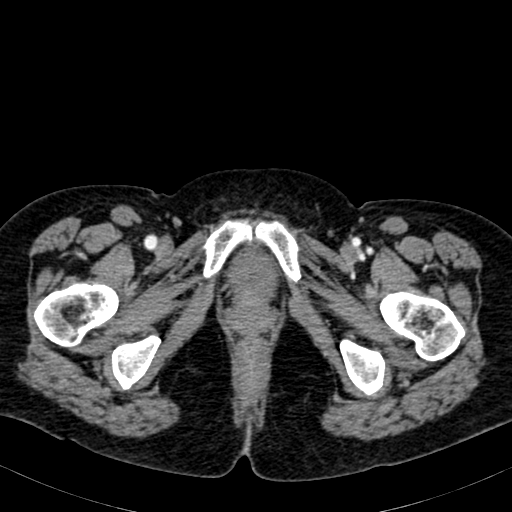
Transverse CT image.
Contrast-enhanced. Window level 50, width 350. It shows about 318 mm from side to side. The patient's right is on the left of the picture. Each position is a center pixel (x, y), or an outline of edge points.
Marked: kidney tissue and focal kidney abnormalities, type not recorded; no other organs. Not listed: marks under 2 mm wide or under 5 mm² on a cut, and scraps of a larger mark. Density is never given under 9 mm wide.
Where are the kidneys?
No kidney is on this slice, which lies about 21 cm below the level of the kidneys.
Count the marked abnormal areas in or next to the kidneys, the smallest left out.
None.